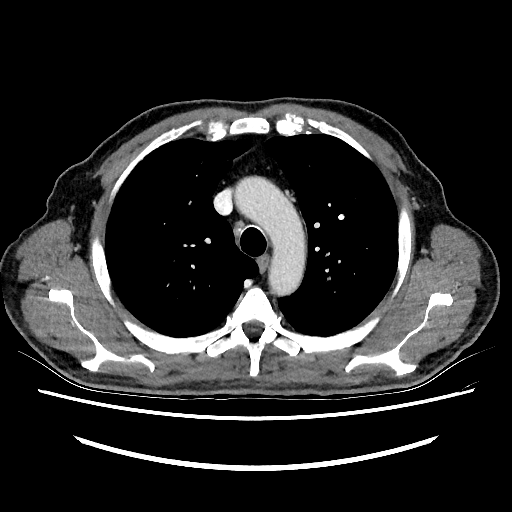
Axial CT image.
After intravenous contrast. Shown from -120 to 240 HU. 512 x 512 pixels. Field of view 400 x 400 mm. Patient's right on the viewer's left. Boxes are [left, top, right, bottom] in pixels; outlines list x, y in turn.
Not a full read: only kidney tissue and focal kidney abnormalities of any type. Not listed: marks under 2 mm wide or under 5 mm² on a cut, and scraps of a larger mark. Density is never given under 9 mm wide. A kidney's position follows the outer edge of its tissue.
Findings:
No kidney is on this slice, which lies about 17 cm above the level of the kidneys.